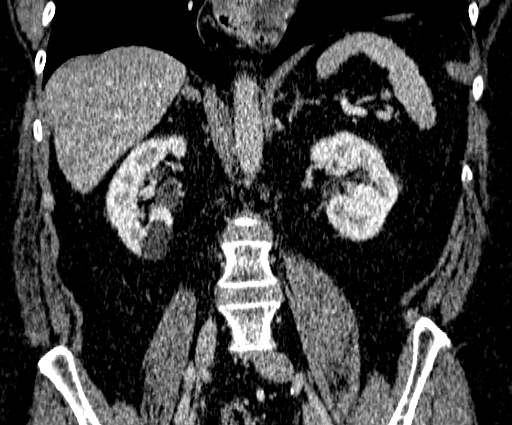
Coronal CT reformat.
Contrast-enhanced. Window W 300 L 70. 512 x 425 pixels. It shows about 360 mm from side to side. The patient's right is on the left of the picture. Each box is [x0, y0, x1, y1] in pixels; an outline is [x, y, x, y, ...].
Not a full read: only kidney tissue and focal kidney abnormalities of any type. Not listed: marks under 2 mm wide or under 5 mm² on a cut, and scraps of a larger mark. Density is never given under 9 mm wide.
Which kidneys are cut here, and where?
Right kidney tissue: in two parts, outline [154, 137, 182, 137, 186, 141, 186, 151, 185, 155, 182, 158, 176, 158, 173, 154, 166, 154, 162, 160, 145, 175, 139, 187, 137, 195, 137, 204, 143, 212, 139, 220, 143, 224, 149, 224, 147, 235, 140, 243, 141, 256, 138, 256, 134, 253, 133, 250, 128, 249, 108, 217, 107, 192, 111, 181, 114, 178, 115, 173, 121, 164, 125, 161, 131, 150, 140, 145, 144, 141, 147, 141] and outline [161, 205, 166, 205, 173, 215, 174, 222, 172, 227, 166, 226, 165, 223, 162, 220, 156, 220, 155, 219, 156, 210]. The left renal parenchyma is at [308, 130, 400, 241].
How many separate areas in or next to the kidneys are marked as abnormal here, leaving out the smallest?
One.
- Abnormality of the right kidney, medial lower third, 30 mm, at [139, 219, 174, 261]; attenuation near 5 HU, darker than the nearby kidney tissue (about 150 HU).